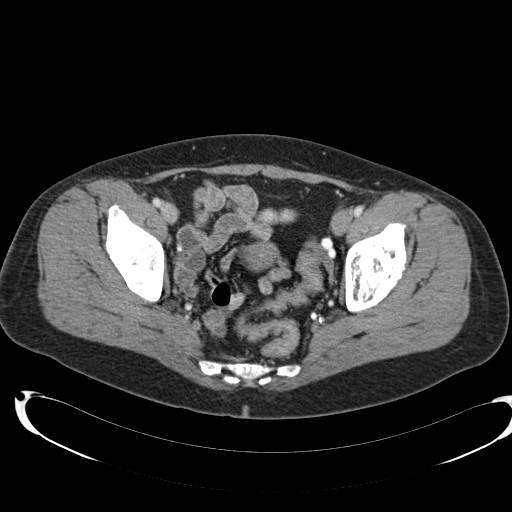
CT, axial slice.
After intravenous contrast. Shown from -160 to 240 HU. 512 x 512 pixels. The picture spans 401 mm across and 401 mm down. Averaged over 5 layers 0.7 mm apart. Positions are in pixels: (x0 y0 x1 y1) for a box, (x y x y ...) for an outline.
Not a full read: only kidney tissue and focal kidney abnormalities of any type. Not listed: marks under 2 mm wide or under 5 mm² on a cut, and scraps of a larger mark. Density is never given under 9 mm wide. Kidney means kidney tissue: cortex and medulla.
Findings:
The slice lies below the level of the kidneys, by about 10 cm; no kidney tissue is cut.